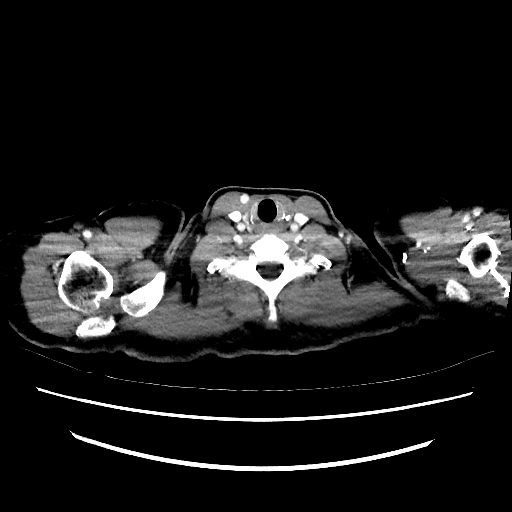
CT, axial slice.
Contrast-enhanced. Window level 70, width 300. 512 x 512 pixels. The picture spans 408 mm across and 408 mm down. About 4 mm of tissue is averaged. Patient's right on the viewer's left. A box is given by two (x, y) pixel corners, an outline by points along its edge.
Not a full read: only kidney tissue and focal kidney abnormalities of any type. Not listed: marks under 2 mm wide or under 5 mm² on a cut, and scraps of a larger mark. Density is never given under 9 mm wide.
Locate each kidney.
This slice is about 28 cm above the level of the kidneys and shows no kidney.
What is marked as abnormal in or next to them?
None.